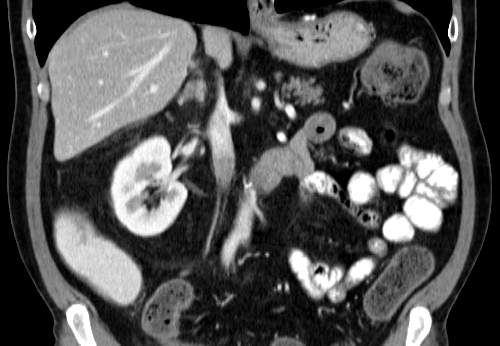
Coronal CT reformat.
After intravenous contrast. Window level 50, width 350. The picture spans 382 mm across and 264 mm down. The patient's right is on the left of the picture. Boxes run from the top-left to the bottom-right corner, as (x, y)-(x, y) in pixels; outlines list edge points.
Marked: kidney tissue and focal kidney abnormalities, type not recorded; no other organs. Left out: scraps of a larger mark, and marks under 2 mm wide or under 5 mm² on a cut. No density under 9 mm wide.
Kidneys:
Right kidney tissue: outline (155, 137) (165, 138) (168, 142) (170, 146) (171, 175) (186, 187) (187, 198) (181, 211) (173, 223) (164, 232) (162, 232) (158, 236) (142, 238) (130, 232) (116, 216) (112, 200) (111, 186) (115, 169) (119, 162) (129, 155) (141, 143). The left kidney is not seen on this cut.
No focal abnormality is marked in the right kidney on this image.